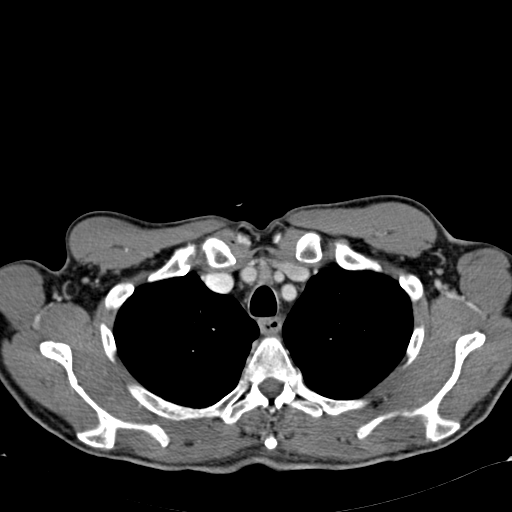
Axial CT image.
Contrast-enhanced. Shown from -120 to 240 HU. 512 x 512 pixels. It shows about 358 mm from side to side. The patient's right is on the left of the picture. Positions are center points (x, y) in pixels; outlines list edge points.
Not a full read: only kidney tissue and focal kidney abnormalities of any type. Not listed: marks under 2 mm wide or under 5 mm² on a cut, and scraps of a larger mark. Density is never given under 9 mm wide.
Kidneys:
This slice is roughly 23 cm above the level of the kidney and shows no kidney.